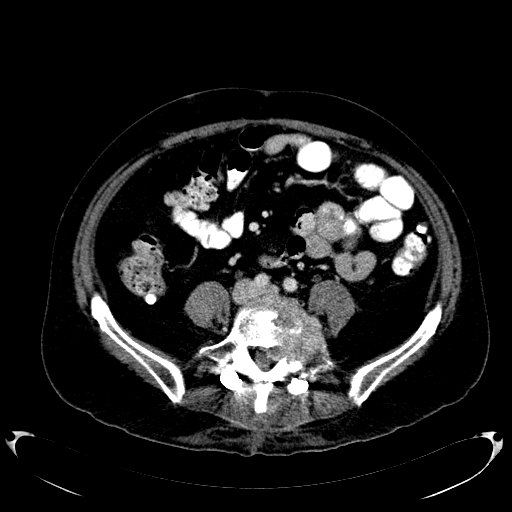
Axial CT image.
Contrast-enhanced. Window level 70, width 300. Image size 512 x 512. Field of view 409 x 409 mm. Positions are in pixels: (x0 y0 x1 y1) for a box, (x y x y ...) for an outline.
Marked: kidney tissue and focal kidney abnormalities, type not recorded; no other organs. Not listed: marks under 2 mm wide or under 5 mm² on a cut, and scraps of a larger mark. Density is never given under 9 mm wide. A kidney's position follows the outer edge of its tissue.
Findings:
The slice lies below the level of the kidneys, by about 4 cm; no kidney tissue is cut.